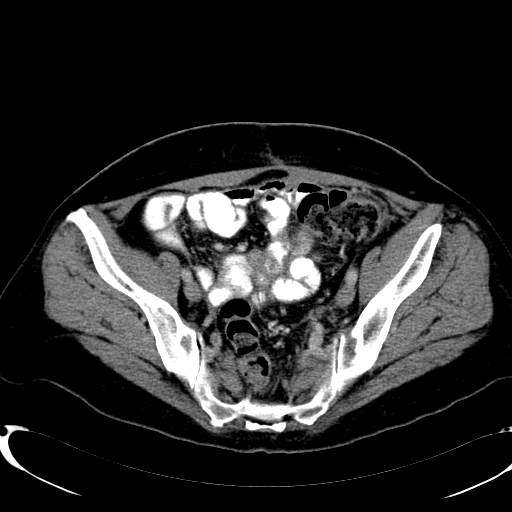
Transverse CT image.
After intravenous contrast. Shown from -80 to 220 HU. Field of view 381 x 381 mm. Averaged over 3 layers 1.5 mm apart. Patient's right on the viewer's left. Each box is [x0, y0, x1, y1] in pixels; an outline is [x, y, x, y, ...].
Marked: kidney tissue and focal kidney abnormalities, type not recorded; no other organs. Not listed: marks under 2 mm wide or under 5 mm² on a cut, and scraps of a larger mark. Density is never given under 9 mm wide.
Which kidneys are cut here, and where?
This slice is about 9 cm below the level of the kidneys and shows no kidney.
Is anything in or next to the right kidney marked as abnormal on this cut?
No.
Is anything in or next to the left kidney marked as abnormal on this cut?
No.